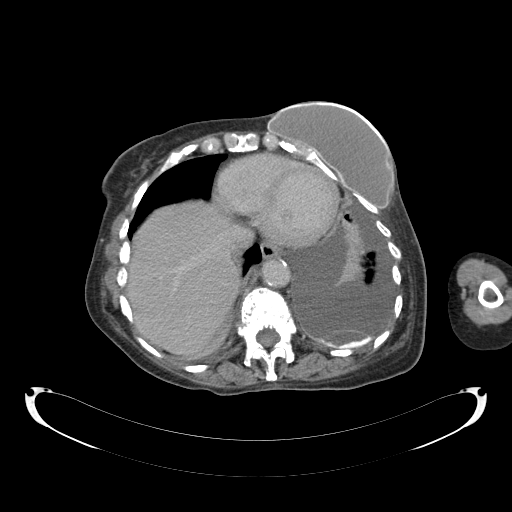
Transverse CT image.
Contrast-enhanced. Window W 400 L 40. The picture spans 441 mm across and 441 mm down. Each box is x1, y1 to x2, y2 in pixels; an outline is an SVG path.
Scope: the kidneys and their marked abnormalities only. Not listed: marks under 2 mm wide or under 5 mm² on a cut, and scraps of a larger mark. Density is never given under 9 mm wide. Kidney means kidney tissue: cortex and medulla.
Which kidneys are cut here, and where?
No kidney is on this slice, which lies less than 3 cm above the level of the kidneys.
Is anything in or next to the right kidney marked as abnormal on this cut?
No.
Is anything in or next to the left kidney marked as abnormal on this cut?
No.